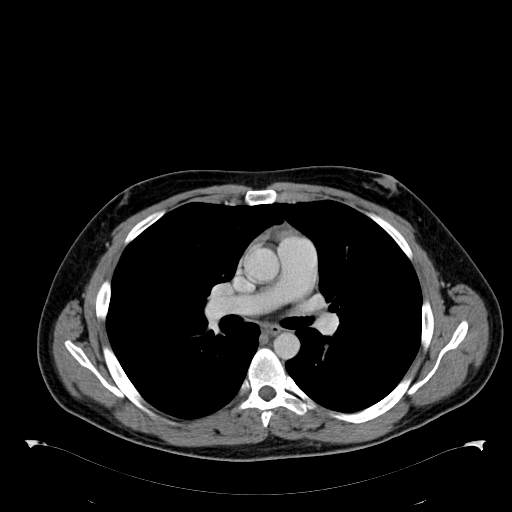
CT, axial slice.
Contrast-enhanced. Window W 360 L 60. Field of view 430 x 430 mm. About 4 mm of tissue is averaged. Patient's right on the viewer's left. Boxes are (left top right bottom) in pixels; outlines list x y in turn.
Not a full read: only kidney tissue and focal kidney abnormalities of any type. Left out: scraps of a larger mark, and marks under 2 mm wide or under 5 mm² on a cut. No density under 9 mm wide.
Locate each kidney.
The slice lies above the level of the kidneys, by about 16 cm; no kidney tissue is cut.
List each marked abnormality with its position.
None.